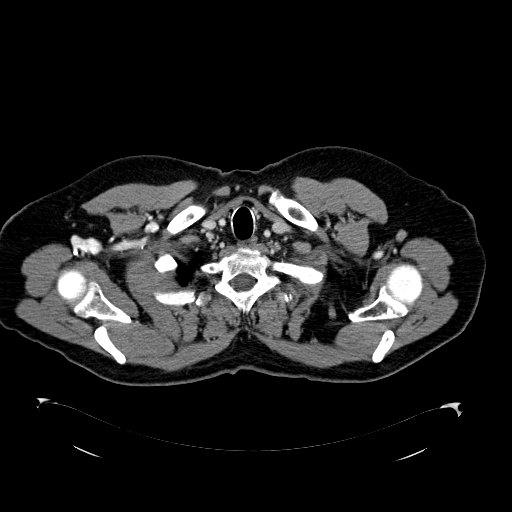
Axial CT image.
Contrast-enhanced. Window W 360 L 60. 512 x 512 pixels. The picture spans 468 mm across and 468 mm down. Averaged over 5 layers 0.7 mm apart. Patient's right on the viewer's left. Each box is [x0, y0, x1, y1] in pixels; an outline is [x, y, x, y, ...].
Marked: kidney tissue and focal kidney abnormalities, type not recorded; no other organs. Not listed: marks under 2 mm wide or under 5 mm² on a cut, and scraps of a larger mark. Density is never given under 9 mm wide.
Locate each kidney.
No kidney is on this slice, which lies roughly 26 cm above the level of the kidneys.
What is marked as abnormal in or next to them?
None.